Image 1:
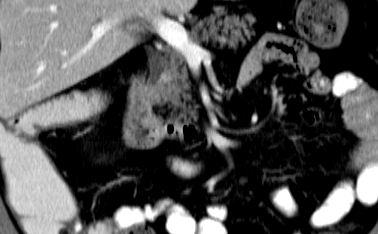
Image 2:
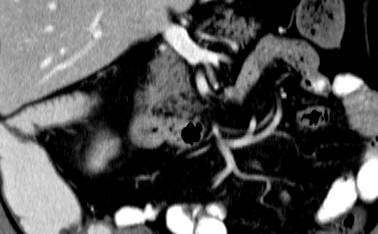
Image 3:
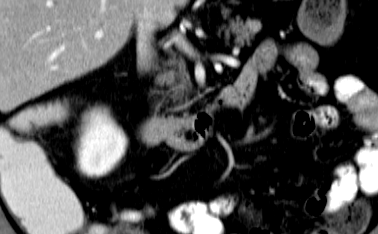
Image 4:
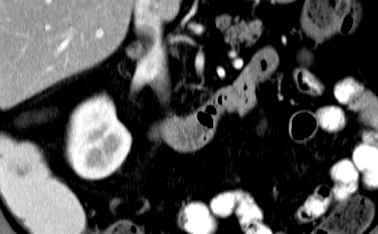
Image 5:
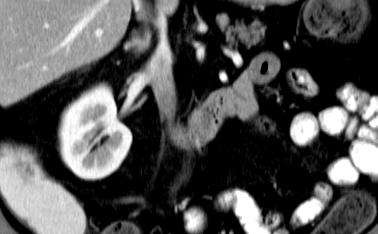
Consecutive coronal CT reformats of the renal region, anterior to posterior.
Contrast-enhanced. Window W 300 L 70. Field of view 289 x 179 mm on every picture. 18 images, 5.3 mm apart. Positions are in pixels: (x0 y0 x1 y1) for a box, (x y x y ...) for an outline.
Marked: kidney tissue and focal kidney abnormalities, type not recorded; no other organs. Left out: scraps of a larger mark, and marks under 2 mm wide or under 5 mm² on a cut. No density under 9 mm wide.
The right kidney comes into view on image 2. On image 5, right kidney (57 83 135 183).
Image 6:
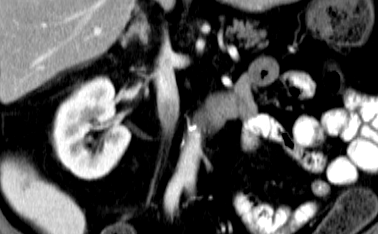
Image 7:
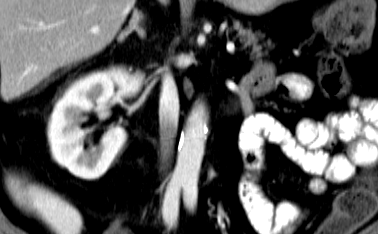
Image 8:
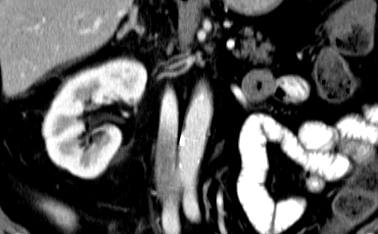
On image 6, right kidney (52 77 132 183). Focal abnormality of the right kidney, medial mid portion, 7 mm, on image 8 at (128 98 135 104).
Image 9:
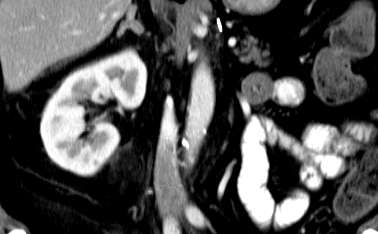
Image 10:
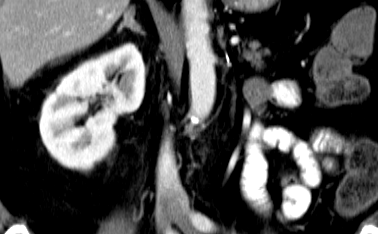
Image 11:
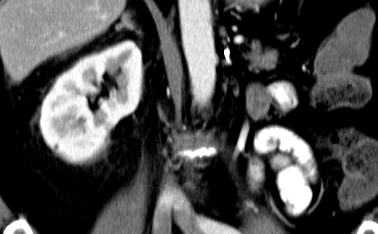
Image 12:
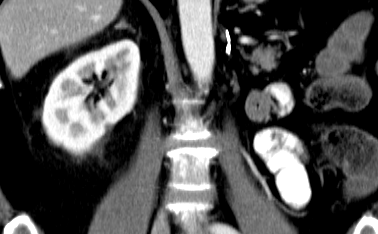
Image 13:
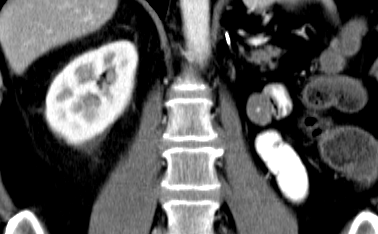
On image 13, right kidney (44 37 140 149). Focal abnormality of the right kidney, posterolateral part, at the junction of the lower pole and mid portion, 8 mm, on image 11 at (53 143 60 150). 7 mm focal abnormality of the right kidney, posteromedial mid portion, on image 12 at (103 122 114 133).
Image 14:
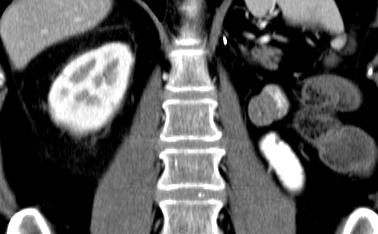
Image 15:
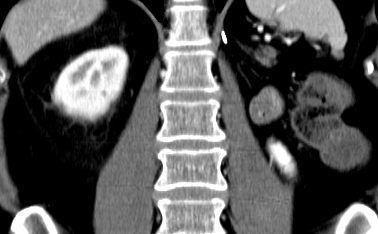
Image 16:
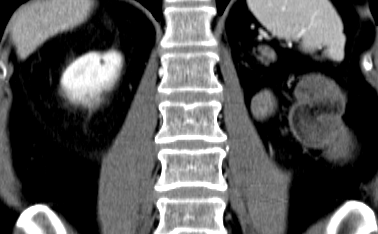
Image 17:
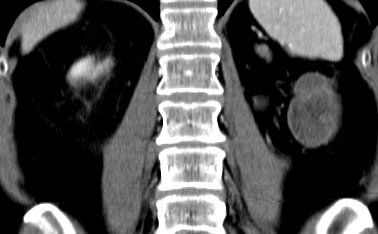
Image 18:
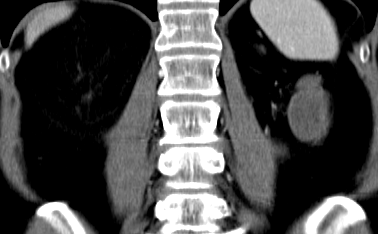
Image 15: right kidney (52 44 129 122). The right kidney has a focal abnormality of 5 mm, posterior upper pole, seen on image 15, (102 90 108 97). 7 mm focal abnormality of the right kidney, posterior upper pole, seen on image 16, (99 58 106 65). The right kidney ends on image 17.
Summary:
The right kidney measures about 12 cm from pole to pole (tissue volume about 240 mL), with five marked focal abnormalities seen on these images.
There is no left kidney.